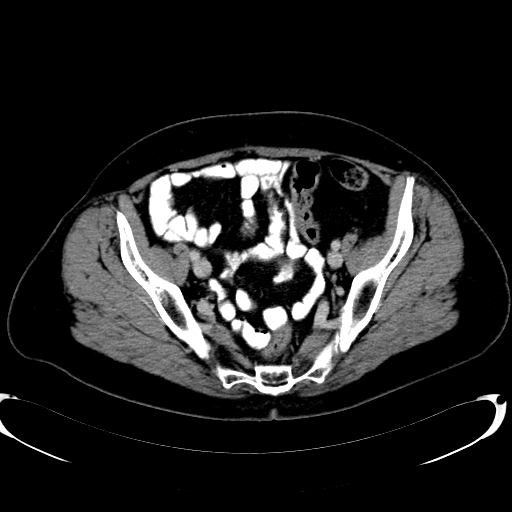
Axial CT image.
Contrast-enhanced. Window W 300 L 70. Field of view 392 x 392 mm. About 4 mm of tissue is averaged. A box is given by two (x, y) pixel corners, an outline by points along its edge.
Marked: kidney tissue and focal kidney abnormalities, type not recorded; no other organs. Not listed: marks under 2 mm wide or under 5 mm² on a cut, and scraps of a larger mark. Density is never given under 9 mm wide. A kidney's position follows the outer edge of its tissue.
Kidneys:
The slice lies below the level of the kidneys, by about 10 cm; no kidney tissue is cut.